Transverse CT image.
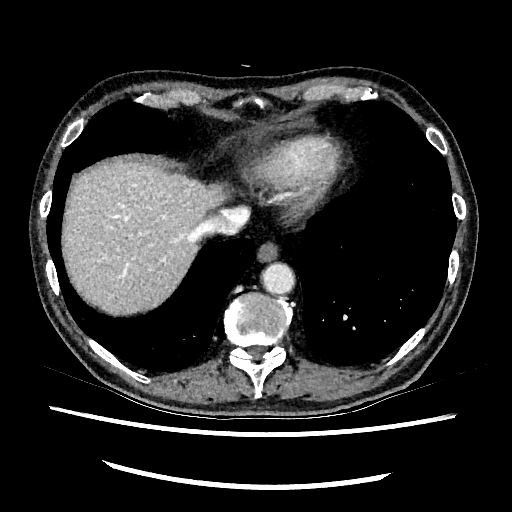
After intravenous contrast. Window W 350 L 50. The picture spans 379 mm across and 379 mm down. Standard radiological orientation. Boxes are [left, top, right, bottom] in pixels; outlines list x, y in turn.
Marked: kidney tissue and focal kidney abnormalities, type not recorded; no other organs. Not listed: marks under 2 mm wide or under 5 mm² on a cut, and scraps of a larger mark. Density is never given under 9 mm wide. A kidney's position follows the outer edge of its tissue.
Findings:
The slice lies above the level of the kidneys, by about 6 cm; no kidney tissue is cut.